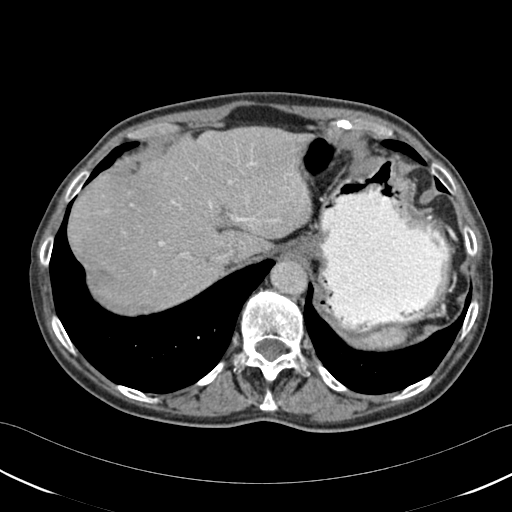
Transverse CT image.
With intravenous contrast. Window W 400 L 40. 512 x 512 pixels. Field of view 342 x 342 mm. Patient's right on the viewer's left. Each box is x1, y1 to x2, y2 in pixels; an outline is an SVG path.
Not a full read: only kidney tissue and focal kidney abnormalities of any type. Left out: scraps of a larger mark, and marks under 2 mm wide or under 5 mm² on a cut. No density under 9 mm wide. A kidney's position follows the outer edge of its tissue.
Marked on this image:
This slice is about 4 cm above the level of the kidneys and shows no kidney.